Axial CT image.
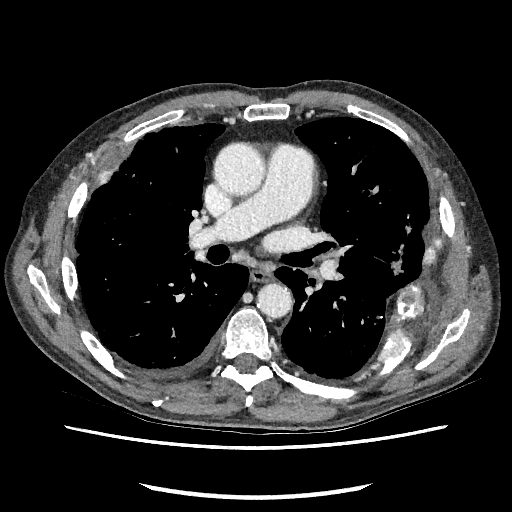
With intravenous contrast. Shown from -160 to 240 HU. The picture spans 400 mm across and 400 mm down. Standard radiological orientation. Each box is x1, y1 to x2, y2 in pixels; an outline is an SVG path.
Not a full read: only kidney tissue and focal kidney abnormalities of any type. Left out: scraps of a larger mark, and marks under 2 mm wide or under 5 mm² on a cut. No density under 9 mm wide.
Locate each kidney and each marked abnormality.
This slice is roughly 12 cm above the level of the kidneys and shows no kidney.